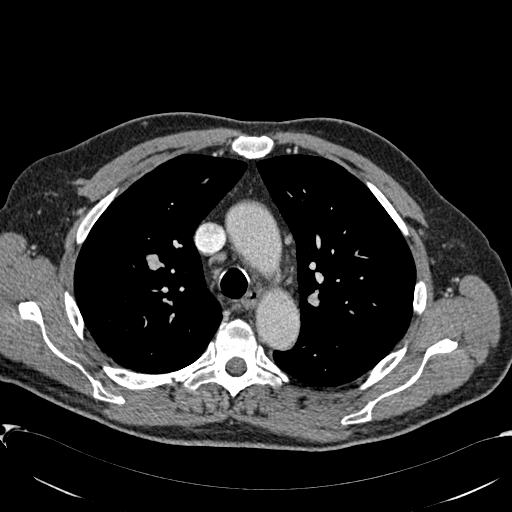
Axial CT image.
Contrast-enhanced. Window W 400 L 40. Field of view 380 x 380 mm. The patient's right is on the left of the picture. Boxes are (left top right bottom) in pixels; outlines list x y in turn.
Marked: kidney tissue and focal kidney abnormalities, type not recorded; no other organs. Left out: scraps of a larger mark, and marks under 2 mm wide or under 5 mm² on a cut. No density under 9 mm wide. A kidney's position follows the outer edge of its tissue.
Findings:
This slice is roughly 20 cm above the level of the kidney and shows no kidney.